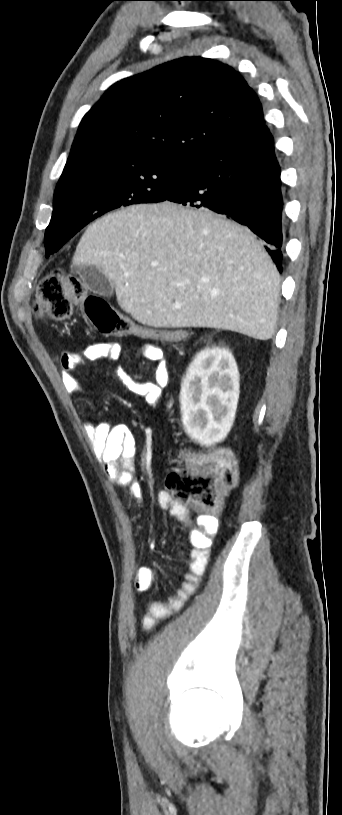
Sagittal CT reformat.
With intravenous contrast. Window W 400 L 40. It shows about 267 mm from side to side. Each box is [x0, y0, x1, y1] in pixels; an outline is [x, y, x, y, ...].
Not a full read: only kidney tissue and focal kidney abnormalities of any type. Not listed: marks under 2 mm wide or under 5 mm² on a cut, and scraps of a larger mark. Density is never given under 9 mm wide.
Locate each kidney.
Right kidney tissue: outline [207, 347, 221, 347, 231, 351, 236, 359, 236, 366, 240, 374, 240, 397, 236, 408, 237, 414, 224, 439, 211, 445, 202, 444, 190, 437, 184, 429, 184, 423, 180, 411, 180, 392, 182, 380, 185, 376, 191, 360, 196, 355, 197, 352].
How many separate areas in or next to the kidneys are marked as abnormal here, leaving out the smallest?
None.
The right kidney shows no marked lesion here.